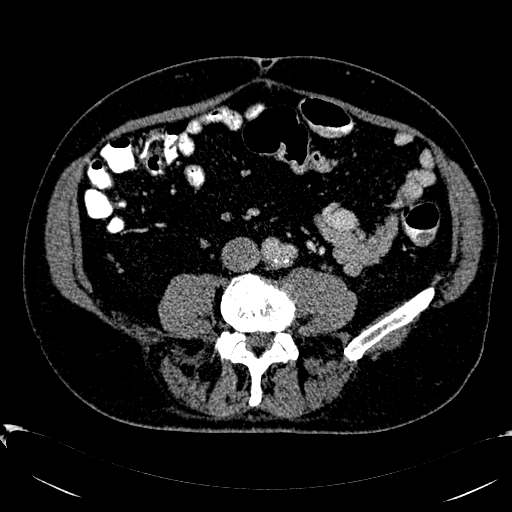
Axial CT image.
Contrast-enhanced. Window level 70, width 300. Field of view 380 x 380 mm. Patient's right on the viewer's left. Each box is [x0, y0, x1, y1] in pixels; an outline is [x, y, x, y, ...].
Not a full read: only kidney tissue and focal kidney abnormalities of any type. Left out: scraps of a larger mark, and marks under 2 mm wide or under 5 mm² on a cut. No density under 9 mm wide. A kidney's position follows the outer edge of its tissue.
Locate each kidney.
No kidney is on this slice, which lies about 3 cm below the level of the kidney.
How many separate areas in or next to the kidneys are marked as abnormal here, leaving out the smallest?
None.